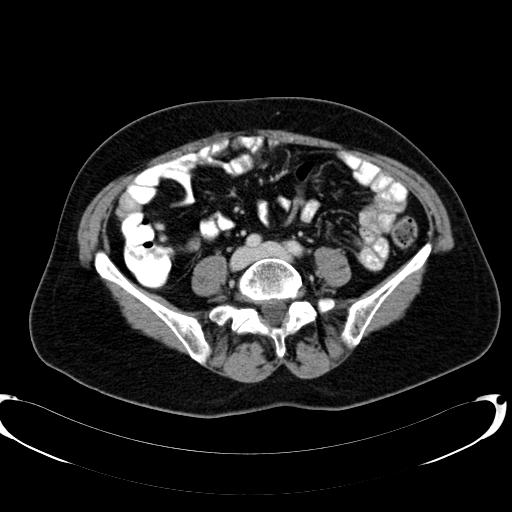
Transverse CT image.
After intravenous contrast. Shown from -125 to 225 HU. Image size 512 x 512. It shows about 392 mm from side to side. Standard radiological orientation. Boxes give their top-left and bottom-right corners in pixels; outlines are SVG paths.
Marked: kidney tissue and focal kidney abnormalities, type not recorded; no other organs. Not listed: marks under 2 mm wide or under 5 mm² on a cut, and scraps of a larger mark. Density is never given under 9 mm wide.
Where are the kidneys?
The slice lies below the level of the kidneys, by about 3 cm; no kidney tissue is cut.
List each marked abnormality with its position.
None.